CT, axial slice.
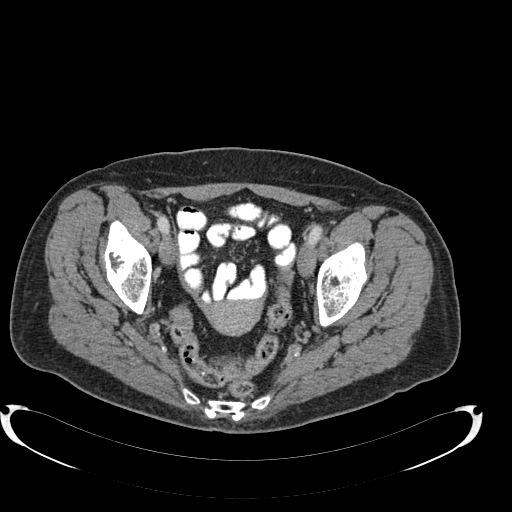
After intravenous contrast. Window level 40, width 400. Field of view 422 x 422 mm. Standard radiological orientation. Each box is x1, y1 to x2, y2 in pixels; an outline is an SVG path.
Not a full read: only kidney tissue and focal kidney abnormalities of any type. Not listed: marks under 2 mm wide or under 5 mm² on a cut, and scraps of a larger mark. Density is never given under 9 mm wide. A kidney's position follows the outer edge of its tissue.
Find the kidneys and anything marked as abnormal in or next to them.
This slice is about 15 cm below the level of the kidneys and shows no kidney.